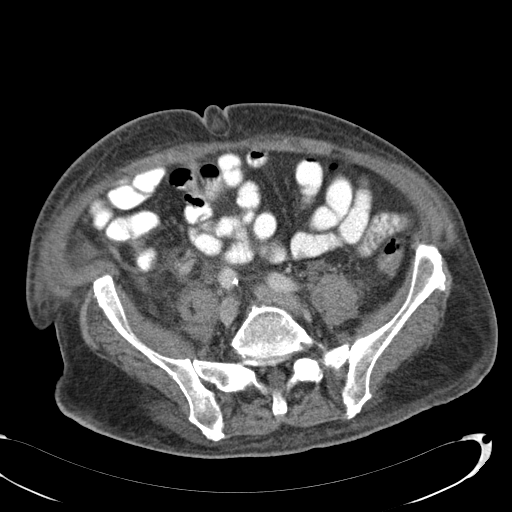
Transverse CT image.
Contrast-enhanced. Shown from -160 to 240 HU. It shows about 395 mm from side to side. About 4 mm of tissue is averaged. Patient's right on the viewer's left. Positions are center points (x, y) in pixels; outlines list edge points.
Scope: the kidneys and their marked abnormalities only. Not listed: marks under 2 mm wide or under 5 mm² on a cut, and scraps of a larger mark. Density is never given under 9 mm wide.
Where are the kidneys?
The slice lies below the level of the kidneys, by less than 3 cm; no kidney tissue is cut.
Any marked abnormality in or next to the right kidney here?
No.
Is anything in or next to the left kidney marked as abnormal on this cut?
No.